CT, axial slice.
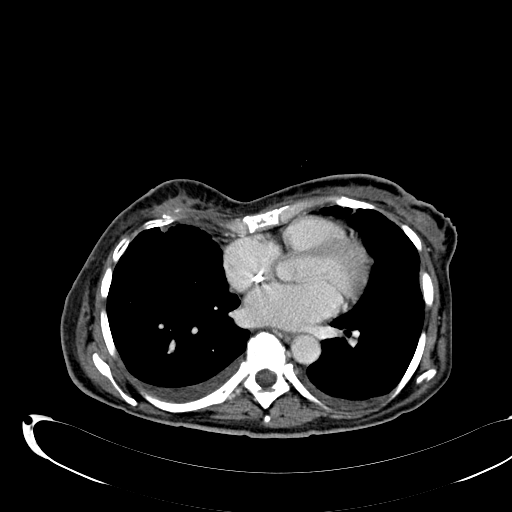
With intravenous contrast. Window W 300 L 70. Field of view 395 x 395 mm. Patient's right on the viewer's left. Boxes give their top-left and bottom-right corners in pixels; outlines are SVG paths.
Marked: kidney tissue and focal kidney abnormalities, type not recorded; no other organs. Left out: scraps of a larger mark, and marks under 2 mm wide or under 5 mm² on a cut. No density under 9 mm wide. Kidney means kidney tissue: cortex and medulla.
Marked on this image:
No kidney is on this slice, which lies roughly 8 cm above the level of the kidneys.